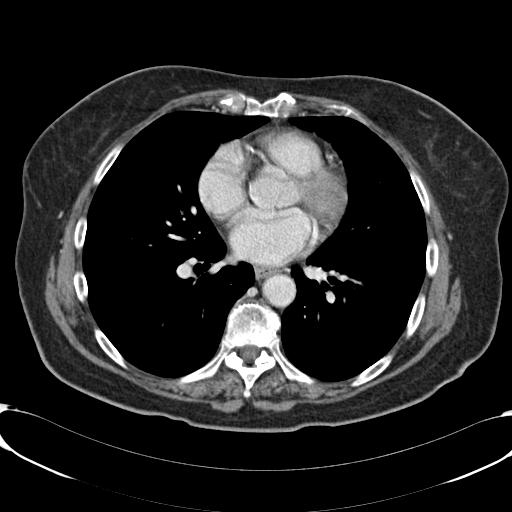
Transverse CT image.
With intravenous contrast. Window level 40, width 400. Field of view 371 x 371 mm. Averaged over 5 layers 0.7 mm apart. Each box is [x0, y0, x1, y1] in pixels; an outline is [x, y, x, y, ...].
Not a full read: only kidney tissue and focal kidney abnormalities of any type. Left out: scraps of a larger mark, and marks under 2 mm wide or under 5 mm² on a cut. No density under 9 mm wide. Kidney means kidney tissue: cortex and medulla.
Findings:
The slice lies above the level of the kidneys, by roughly 9 cm; no kidney tissue is cut.